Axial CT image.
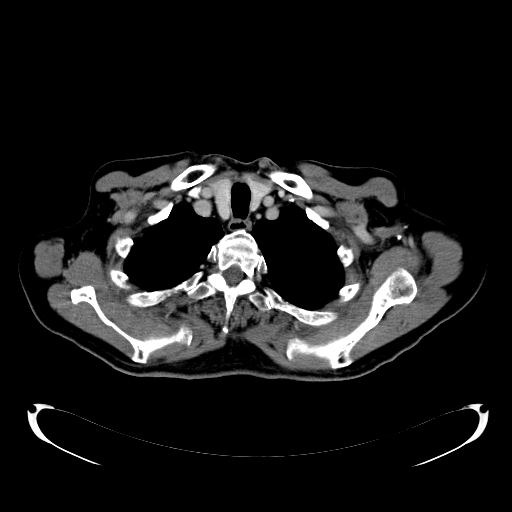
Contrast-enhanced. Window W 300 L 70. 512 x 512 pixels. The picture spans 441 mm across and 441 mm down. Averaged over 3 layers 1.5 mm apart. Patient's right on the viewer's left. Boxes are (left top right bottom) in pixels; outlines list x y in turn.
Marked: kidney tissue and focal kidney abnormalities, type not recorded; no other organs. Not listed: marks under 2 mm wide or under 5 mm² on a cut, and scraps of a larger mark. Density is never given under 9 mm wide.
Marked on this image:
This slice is about 24 cm above the level of the kidneys and shows no kidney.